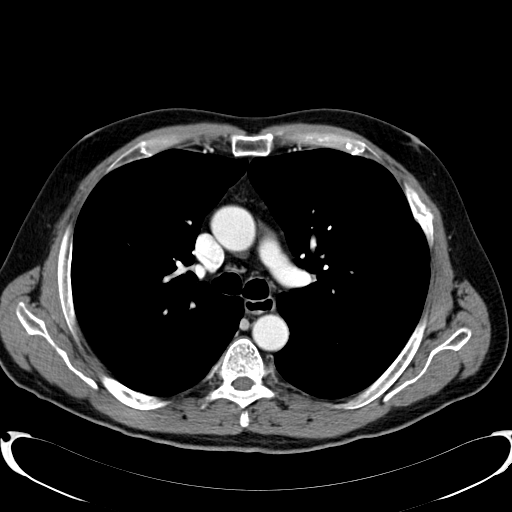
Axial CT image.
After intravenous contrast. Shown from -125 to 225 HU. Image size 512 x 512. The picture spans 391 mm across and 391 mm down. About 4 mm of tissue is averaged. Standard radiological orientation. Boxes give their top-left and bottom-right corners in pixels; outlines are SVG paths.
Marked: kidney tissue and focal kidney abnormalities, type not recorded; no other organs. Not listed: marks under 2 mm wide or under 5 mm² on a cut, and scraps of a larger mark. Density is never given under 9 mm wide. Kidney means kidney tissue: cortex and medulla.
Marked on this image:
The slice lies above the level of the kidney, by roughly 20 cm; no kidney tissue is cut.